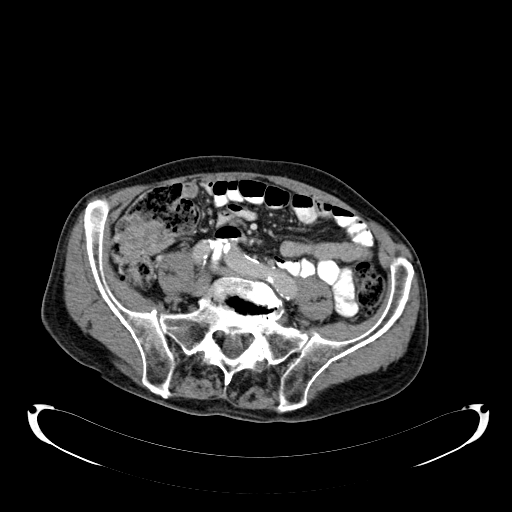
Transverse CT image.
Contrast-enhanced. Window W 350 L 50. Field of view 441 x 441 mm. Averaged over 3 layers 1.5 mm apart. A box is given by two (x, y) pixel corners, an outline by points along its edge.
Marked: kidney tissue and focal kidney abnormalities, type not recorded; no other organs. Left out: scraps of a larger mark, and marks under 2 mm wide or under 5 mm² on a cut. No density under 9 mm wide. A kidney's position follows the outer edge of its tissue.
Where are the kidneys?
No kidney is on this slice, which lies less than 3 cm below the level of the kidneys.
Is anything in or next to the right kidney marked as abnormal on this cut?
No.
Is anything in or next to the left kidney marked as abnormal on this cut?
No.